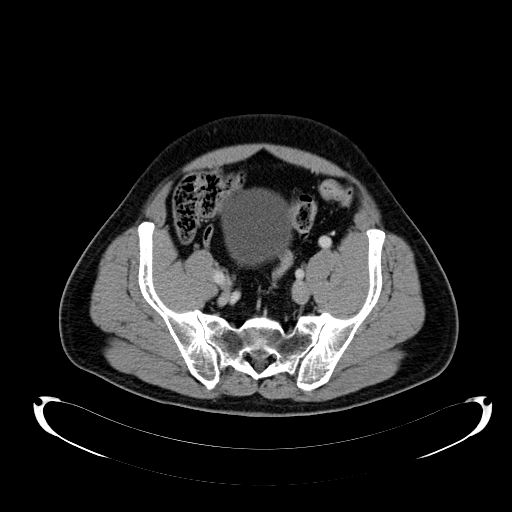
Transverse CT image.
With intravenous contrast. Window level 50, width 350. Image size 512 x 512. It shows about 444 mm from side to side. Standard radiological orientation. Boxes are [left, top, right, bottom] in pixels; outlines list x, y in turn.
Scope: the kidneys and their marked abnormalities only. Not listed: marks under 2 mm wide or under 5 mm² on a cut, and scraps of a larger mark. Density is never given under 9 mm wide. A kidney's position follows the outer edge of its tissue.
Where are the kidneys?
This slice is roughly 9 cm below the level of the kidneys and shows no kidney.
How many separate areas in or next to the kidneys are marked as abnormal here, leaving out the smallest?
None.